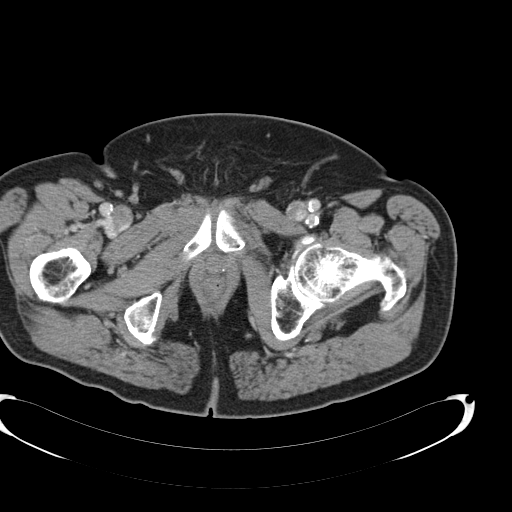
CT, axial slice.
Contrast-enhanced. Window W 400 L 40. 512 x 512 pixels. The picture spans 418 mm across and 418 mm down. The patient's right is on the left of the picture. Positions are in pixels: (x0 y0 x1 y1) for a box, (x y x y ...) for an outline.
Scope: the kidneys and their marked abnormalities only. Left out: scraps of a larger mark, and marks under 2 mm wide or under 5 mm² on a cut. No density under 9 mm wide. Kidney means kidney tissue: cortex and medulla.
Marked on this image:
No kidney is on this slice, which lies roughly 18 cm below the level of the kidneys.